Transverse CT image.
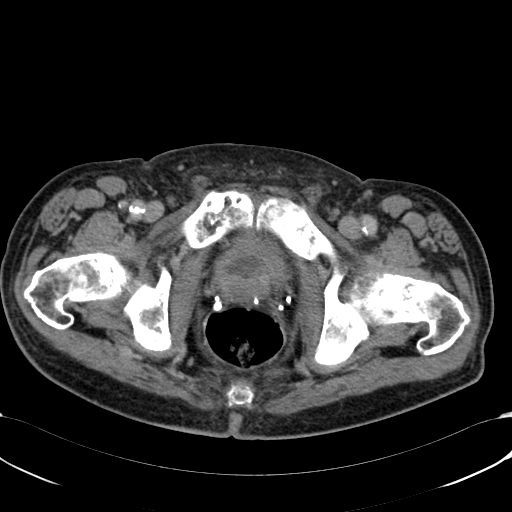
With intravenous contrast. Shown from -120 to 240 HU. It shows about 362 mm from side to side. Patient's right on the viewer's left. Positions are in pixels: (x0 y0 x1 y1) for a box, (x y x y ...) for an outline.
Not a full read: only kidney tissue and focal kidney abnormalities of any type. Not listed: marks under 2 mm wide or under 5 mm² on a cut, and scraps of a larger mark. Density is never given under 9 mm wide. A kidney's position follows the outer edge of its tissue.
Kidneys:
The slice lies below the level of the kidneys, by about 18 cm; no kidney tissue is cut.